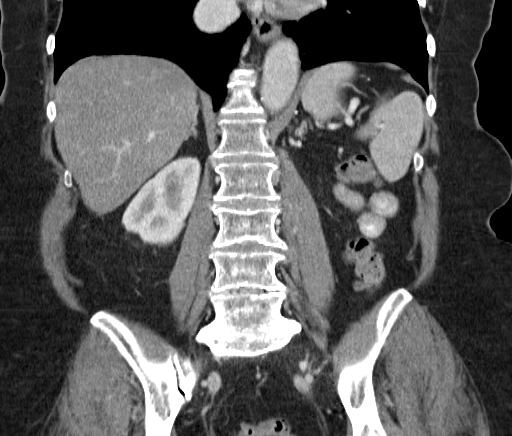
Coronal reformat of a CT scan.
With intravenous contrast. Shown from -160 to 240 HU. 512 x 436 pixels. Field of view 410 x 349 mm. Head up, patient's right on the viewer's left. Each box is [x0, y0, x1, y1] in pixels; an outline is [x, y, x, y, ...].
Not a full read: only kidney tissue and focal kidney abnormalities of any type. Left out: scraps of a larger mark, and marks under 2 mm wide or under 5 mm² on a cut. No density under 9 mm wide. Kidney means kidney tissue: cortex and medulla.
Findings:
Right kidney [121, 153, 200, 244]. The left kidney is not seen on this cut.
No focal abnormality is marked in the right kidney on this image.